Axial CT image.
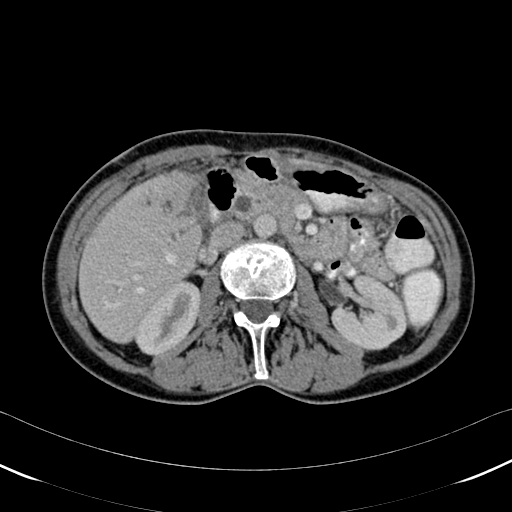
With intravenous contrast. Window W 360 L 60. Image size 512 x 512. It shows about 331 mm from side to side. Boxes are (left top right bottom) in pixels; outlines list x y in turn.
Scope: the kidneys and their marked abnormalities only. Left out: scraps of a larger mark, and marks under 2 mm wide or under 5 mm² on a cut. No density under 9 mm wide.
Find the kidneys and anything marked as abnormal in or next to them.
Right kidney (134 280 202 356); the slice crosses its upper pole. Left kidney (330 274 407 352), at the level of its mid portion.
No focal abnormality is marked in either kidney on this image.